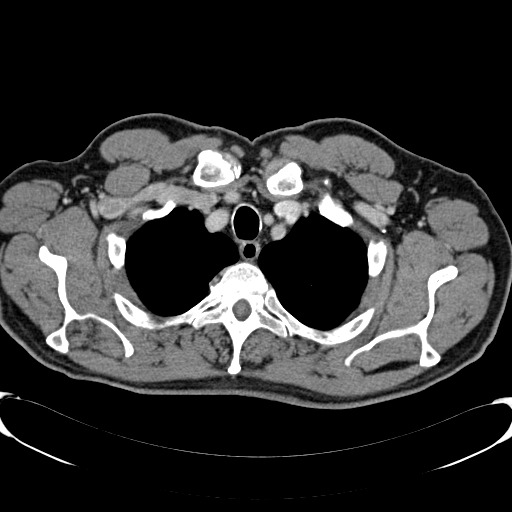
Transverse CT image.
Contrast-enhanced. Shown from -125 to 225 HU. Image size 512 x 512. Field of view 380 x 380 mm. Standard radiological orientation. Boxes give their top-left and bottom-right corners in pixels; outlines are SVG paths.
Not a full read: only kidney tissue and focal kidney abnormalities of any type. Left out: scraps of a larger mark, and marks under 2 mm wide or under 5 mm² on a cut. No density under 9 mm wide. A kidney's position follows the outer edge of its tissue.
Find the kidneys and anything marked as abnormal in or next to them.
No kidney is on this slice, which lies roughly 25 cm above the level of the kidneys.